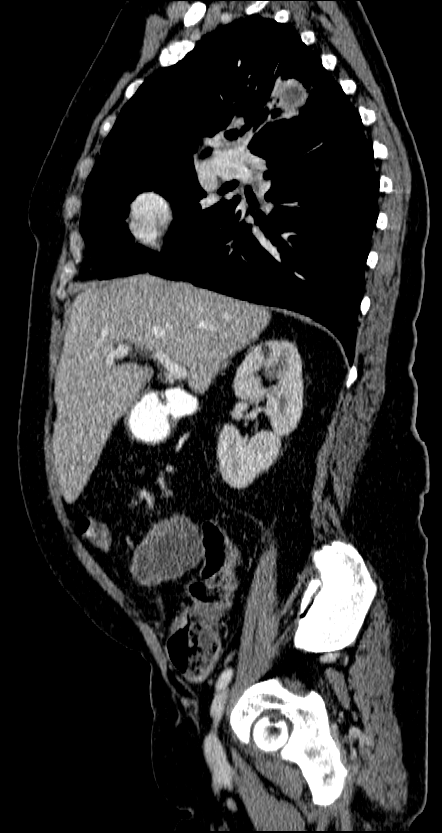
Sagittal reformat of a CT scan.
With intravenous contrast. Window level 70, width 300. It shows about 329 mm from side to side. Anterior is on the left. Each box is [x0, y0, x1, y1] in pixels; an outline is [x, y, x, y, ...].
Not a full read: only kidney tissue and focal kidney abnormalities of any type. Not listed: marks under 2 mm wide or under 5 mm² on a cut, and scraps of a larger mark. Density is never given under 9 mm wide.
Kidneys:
The right renal parenchyma is at [216, 337, 305, 492].
8 mm focal lesion of the right kidney, upper pole, at [259, 344, 272, 356].